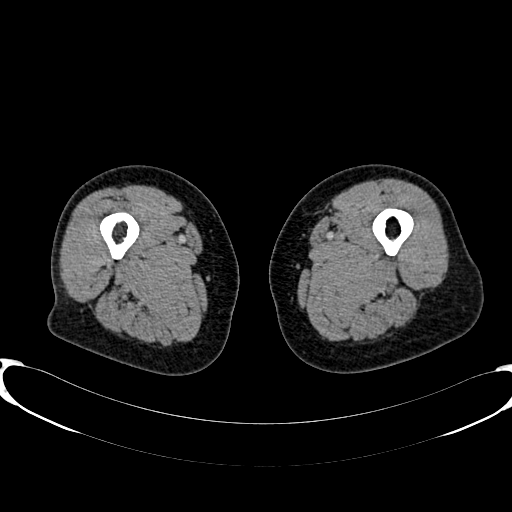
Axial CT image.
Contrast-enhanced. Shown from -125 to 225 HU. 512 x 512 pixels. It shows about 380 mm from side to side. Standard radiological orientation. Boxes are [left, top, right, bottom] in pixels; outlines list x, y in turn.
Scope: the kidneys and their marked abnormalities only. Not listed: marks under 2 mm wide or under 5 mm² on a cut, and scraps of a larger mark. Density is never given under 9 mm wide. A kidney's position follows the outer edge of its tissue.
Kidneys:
This slice is about 33 cm below the level of the kidneys and shows no kidney.